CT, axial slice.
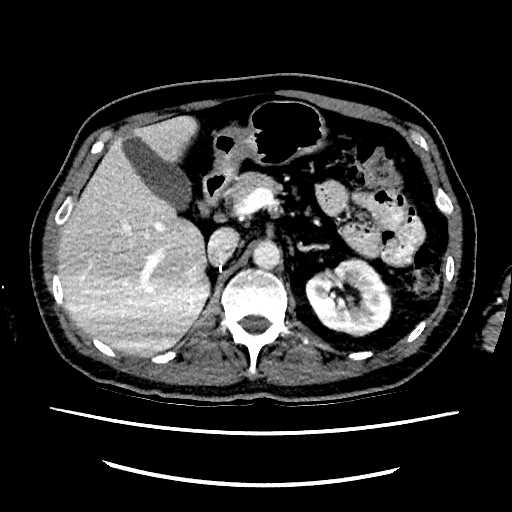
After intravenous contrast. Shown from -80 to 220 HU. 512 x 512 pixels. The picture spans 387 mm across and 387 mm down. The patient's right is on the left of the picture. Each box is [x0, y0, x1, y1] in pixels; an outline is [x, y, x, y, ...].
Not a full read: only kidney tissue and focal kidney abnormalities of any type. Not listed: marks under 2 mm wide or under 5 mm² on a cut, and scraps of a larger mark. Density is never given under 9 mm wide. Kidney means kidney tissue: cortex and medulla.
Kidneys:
The right renal fossa holds no kidney. Left kidney tissue: [304, 257, 393, 339].
Left renal abnormality, at [384, 286, 392, 297]; only its edge is cut here.